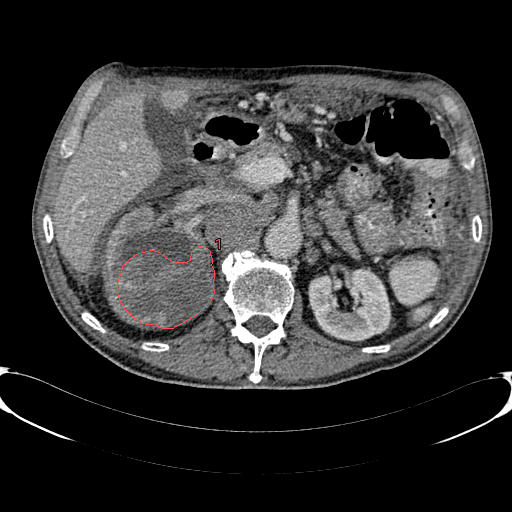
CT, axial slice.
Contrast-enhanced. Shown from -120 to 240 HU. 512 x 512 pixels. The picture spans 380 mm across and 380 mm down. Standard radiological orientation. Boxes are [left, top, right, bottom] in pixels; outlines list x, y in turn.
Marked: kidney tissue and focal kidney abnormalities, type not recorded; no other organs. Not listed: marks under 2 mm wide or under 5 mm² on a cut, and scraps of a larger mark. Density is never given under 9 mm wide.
Right kidney tissue: outline [137, 208, 150, 208, 154, 213, 153, 229, 150, 233, 149, 238, 139, 244, 150, 252, 137, 256, 124, 267, 119, 283, 119, 293, 125, 307, 135, 317, 143, 322, 155, 322, 164, 328, 159, 330, 145, 330, 145, 328, 135, 327, 117, 314, 108, 302, 106, 294, 106, 285, 103, 278, 101, 254, 103, 251, 103, 247, 106, 244, 107, 238, 121, 219, 130, 211]. Left kidney tissue: outline [356, 269, 369, 269, 374, 274, 379, 276, 381, 281, 383, 282, 385, 289, 387, 290, 389, 304, 391, 305, 391, 324, 389, 324, 388, 329, 384, 333, 374, 335, 373, 337, 365, 341, 340, 340, 339, 338, 331, 337, 330, 335, 325, 333, 319, 326, 317, 320, 315, 319, 314, 312, 310, 306, 309, 287, 311, 280, 316, 278, 317, 276, 329, 276, 331, 279, 331, 285, 333, 286, 333, 294, 337, 299, 338, 309, 342, 311, 349, 311, 350, 313, 351, 313, 354, 307, 360, 307, 362, 304, 360, 302, 356, 303, 356, 300, 350, 295, 348, 288, 345, 284, 345, 275, 347, 275, 348, 272, 355, 271]; the slice crosses its interpolar region.
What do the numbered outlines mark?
1. 75 by 60 mm lesion of the right kidney, mean about 35 HU, close to the kidney tissue beside it (about 40 HU).